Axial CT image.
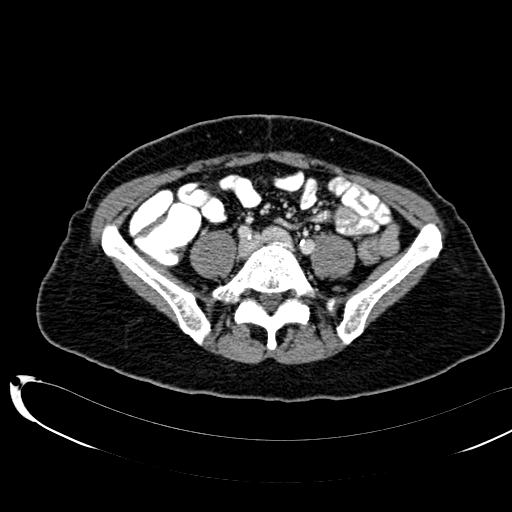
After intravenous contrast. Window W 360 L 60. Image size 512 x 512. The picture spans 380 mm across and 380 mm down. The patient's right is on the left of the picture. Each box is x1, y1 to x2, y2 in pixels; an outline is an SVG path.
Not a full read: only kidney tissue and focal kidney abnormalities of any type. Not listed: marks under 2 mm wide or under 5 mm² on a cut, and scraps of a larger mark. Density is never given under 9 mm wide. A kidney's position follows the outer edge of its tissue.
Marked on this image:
No kidney is on this slice, which lies about 4 cm below the level of the kidneys.